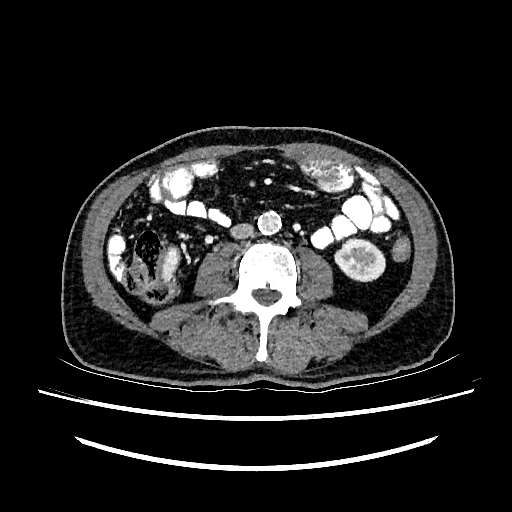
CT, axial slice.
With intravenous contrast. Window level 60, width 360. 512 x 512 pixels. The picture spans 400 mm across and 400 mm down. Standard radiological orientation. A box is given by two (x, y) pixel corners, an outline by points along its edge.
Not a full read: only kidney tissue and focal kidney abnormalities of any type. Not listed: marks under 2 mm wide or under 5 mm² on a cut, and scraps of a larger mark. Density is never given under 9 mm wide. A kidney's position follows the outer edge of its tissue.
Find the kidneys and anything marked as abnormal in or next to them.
No right kidney on this image. Left kidney tissue: outline (348, 239) (363, 239) (374, 244) (383, 252) (385, 256) (385, 268) (383, 273) (378, 278) (375, 280) (357, 280) (347, 275) (340, 268) (336, 262) (335, 253) (336, 250) (339, 250) (342, 247) (344, 241), at the level of its lower pole.
No abnormality is recorded in the left kidney on this cut.